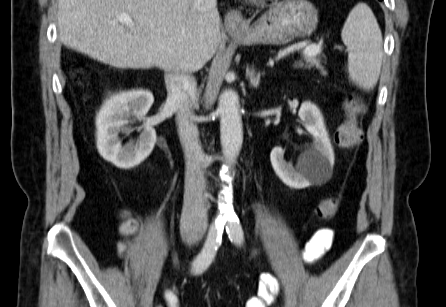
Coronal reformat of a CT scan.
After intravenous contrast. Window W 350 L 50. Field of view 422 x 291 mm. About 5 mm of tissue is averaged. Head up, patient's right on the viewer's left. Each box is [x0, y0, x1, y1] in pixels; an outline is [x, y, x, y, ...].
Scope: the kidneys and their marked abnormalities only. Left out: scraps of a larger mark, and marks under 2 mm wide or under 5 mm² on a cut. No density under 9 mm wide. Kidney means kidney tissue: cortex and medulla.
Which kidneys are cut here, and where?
The right renal parenchyma is at [94, 87, 159, 171]. Left kidney tissue: in two parts, outline [276, 146, 282, 147, 285, 160, 288, 163, 293, 164, 298, 160, 295, 166, 295, 168, 309, 183, 308, 187, 306, 187, 302, 190, 291, 189, 276, 174, 270, 160, 271, 152, 274, 147] and outline [305, 101, 311, 102, 317, 106, 322, 113, 328, 133, 328, 137, 330, 139, 334, 154, 333, 164, 330, 163, 328, 153, 323, 149, 317, 149, 315, 147, 311, 135, 299, 117, 300, 108].
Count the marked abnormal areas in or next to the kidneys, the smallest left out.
One.
The left kidney has a lesion of 4.1 x 3.5 cm, lateral lower third, outline [305, 145, 314, 145, 319, 149, 324, 149, 328, 151, 333, 172, 331, 178, 323, 185, 319, 186, 310, 185, 295, 169, 301, 153, 304, 151]; attenuation near 10 HU, darker than the nearby kidney tissue (about 80 HU).